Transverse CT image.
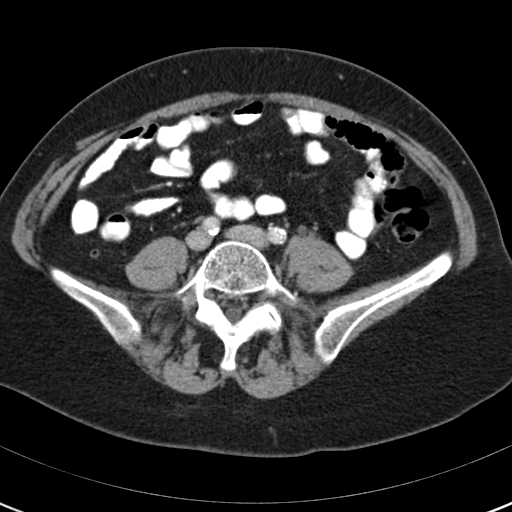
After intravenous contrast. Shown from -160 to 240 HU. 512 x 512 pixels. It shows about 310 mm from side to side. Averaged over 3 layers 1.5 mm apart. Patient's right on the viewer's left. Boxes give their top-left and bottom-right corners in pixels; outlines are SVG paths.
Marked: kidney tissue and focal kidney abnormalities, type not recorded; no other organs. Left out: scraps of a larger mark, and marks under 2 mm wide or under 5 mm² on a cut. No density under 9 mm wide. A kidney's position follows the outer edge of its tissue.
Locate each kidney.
No kidney is on this slice, which lies about 7 cm below the level of the kidneys.
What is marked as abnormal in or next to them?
None.